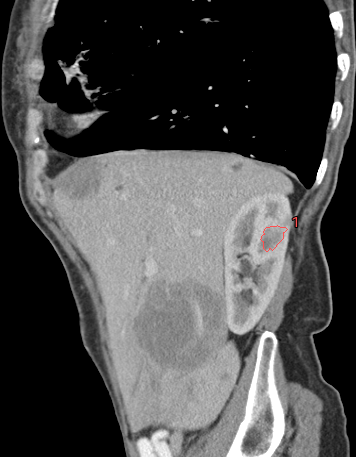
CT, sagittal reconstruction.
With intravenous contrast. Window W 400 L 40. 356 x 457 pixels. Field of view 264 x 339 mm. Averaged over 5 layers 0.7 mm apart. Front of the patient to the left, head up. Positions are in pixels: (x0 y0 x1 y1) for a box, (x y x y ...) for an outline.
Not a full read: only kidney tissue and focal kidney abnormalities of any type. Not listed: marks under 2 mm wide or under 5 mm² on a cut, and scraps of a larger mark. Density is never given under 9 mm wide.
Right kidney tissue: (223 192 294 338).
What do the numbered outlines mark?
1. 21 x 14 mm abnormality of the right kidney, posterior part, attenuation near 75 HU, hypodense to the adjacent parenchyma (130 HU).
Marked but not outlined on the picture:
6 x 4 mm abnormality of the right kidney, at (243 235 253 243).
Abnormality of the right kidney, 7 x 6 mm, at (283 215 294 227).